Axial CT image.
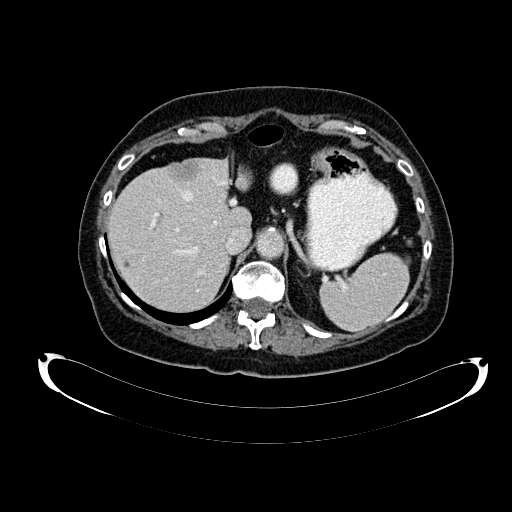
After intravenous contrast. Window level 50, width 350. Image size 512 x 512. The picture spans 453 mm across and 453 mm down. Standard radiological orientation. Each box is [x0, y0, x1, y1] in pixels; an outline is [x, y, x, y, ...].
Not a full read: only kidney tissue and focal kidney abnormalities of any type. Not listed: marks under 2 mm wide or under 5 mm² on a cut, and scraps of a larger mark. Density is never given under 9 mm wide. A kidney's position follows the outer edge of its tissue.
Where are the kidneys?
No kidney is on this slice, which lies less than 3 cm above the level of the kidneys.
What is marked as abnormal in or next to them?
None.